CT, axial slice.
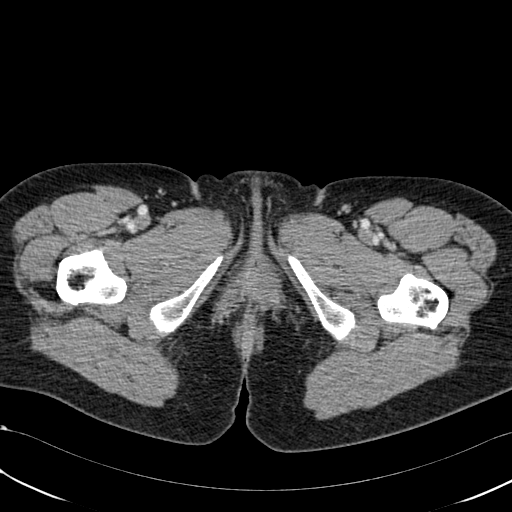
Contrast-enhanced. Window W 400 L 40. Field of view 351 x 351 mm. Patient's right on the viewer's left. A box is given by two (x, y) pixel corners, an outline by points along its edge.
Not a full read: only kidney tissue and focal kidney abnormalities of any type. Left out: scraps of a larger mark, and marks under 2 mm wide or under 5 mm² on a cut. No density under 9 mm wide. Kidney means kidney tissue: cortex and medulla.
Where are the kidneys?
This slice is roughly 23 cm below the level of the kidneys and shows no kidney.
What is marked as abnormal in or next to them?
None.